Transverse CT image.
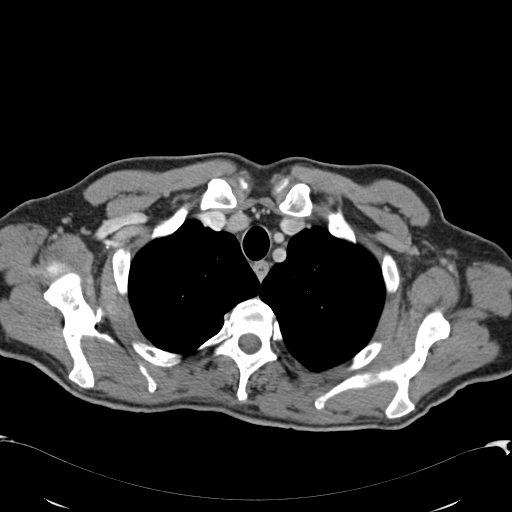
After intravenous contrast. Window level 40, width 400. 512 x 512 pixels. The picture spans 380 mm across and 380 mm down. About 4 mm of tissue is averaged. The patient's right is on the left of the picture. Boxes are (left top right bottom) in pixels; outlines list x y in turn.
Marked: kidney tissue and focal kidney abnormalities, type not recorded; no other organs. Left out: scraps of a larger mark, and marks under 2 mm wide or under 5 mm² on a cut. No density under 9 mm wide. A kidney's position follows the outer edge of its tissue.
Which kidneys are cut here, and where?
This slice is roughly 22 cm above the level of the kidneys and shows no kidney.
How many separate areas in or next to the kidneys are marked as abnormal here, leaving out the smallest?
None.